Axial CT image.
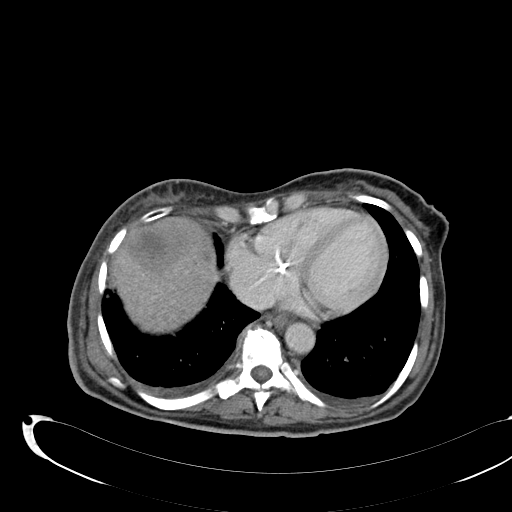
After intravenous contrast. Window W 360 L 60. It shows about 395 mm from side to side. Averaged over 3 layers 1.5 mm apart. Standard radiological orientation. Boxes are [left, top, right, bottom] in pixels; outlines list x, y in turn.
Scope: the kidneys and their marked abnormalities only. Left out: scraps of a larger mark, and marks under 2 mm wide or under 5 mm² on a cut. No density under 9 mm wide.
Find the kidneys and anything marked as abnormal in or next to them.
No kidney is on this slice, which lies about 5 cm above the level of the kidneys.